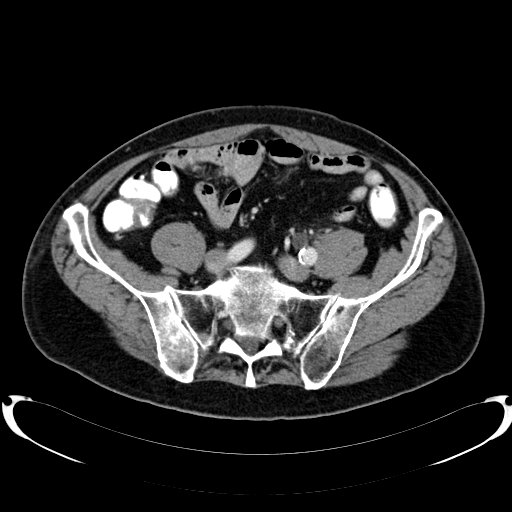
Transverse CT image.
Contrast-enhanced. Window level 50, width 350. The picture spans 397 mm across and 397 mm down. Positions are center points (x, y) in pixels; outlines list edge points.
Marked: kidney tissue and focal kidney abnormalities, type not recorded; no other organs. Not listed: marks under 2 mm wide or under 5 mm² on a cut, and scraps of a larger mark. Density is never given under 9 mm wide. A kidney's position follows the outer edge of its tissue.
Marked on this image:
This slice is about 6 cm below the level of the kidneys and shows no kidney.